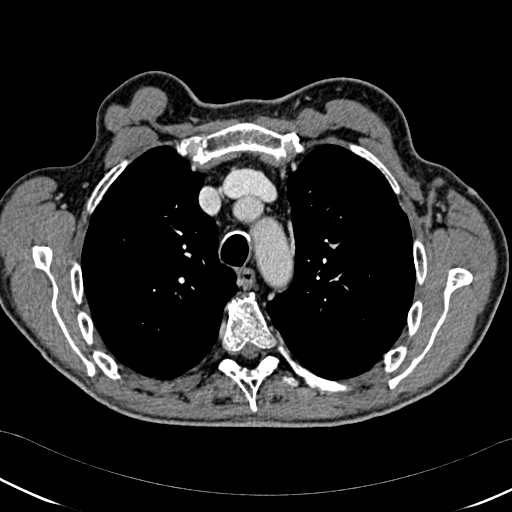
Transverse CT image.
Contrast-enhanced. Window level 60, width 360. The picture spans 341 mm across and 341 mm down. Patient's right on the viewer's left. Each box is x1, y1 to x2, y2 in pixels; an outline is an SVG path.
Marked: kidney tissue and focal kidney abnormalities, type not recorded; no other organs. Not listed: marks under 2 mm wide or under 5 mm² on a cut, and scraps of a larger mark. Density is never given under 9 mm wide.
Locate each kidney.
No kidney is on this slice, which lies about 18 cm above the level of the kidneys.
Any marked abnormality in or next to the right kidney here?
No.
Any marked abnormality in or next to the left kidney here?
No.